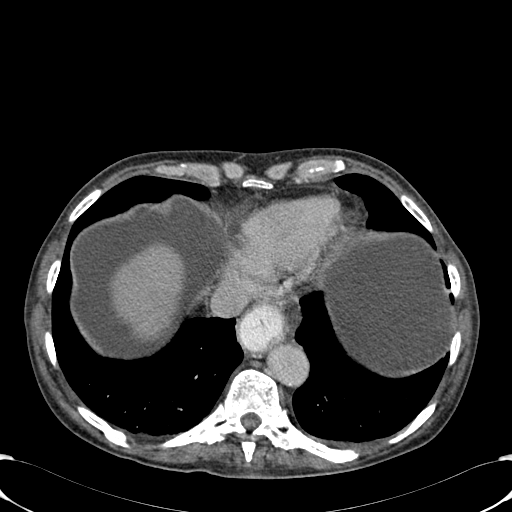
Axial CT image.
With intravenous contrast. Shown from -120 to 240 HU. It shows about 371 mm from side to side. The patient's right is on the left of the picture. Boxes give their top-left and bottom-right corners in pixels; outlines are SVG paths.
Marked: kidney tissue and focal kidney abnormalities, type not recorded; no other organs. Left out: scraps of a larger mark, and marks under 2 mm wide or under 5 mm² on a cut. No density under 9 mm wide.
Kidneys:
No kidney is on this slice, which lies roughly 10 cm above the level of the kidneys.